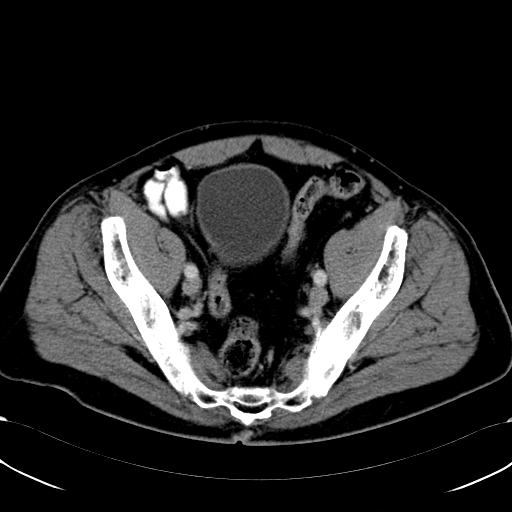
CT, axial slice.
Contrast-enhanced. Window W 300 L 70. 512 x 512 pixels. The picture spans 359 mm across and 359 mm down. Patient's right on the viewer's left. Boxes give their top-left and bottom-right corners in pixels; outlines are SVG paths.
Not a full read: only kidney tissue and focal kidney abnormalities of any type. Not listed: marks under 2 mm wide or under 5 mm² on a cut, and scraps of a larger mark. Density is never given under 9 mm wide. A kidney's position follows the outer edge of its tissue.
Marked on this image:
No kidney is on this slice, which lies roughly 10 cm below the level of the kidneys.